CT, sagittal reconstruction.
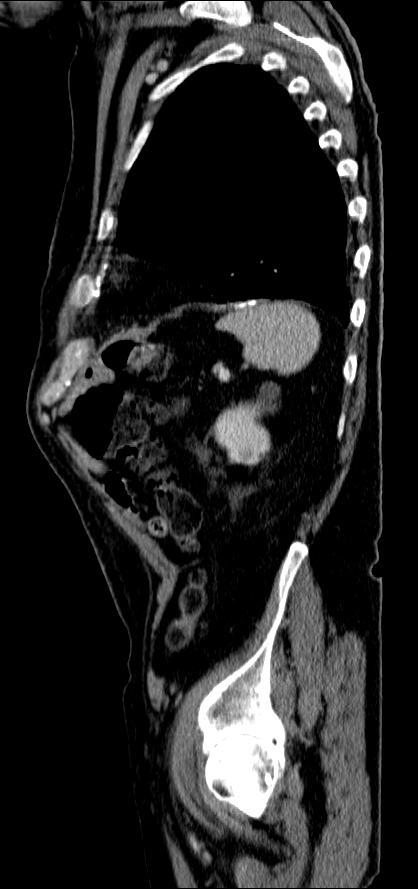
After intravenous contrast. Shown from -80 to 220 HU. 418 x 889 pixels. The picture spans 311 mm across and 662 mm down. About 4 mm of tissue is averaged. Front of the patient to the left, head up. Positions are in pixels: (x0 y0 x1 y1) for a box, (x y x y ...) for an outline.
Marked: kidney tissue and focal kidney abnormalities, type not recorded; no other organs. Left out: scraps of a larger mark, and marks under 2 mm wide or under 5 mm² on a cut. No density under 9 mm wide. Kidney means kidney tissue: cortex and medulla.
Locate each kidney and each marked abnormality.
Left kidney tissue: outline (259 401 268 401 272 405 271 411 268 413 262 413 260 415 260 419 263 422 263 425 270 439 269 450 265 456 260 455 258 457 258 464 254 468 244 468 239 465 230 464 227 459 227 452 220 446 216 439 216 431 214 427 215 423 228 408 235 407 241 403 251 405).
7 mm focal abnormality of the left kidney, lower pole, at (210 467 220 478). Focal abnormality of the left kidney, posterior part, 8 mm, at (256 451 267 464). 16 mm focal abnormality of the left kidney, upper pole, at (260 380 279 400); average density 10 HU, close to water in density.
Summary: three marked focal abnormalities; the largest, on the left, measures 16 mm.